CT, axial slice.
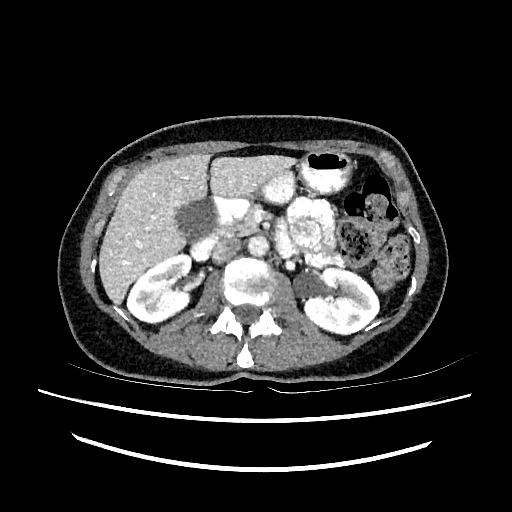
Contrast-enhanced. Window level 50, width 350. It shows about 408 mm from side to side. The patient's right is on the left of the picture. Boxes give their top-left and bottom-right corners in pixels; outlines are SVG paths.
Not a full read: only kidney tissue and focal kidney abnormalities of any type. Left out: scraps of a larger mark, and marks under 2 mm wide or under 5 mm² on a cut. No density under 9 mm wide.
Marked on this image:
The right renal parenchyma is at x1=125 y1=253 x2=194 y2=324, cut through its mid portion. Left kidney x1=303 y1=267 x2=382 y2=337, cut through its mid portion.
No focal abnormality is marked in either kidney on this image.